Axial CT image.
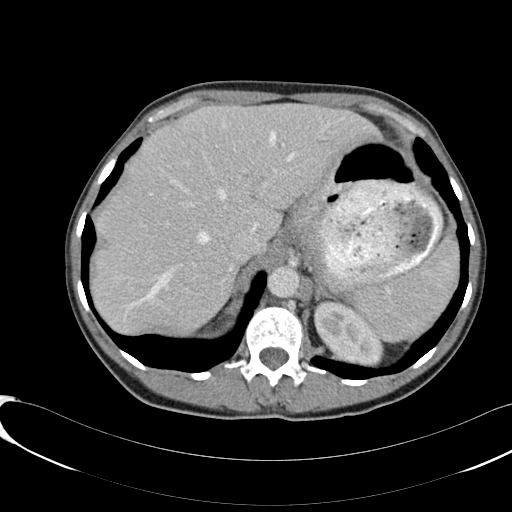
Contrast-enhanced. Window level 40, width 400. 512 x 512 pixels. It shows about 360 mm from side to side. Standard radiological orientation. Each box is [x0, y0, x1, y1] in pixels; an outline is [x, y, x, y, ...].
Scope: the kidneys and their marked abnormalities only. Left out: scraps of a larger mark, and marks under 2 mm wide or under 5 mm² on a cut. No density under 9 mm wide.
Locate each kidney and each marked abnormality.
The right kidney ends at about this level. Left kidney [312, 300, 384, 367], at the level of its upper pole.
No focal abnormality is recorded in the left kidney on this cut.